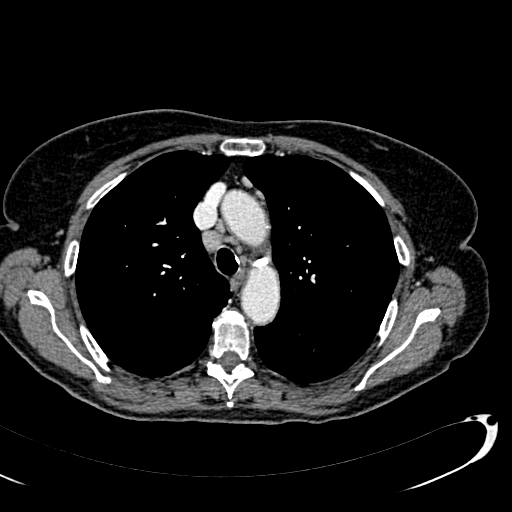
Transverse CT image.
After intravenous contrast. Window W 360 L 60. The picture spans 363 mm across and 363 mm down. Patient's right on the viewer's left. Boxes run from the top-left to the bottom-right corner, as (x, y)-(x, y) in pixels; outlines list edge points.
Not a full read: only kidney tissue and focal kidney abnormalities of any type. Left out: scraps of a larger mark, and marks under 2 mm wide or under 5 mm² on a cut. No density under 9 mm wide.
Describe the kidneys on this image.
No kidney is on this slice, which lies roughly 19 cm above the level of the kidneys.